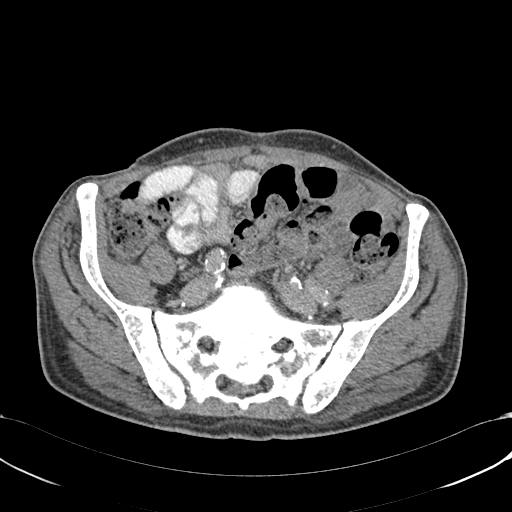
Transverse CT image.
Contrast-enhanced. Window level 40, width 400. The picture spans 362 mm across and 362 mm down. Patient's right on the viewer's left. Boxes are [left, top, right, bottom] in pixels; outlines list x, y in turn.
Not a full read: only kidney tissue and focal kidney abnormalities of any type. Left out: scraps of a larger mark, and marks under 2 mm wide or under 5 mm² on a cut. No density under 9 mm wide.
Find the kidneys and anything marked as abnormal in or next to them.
The slice lies below the level of the kidneys, by roughly 7 cm; no kidney tissue is cut.